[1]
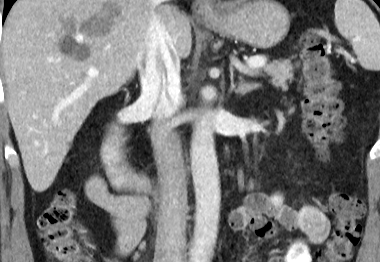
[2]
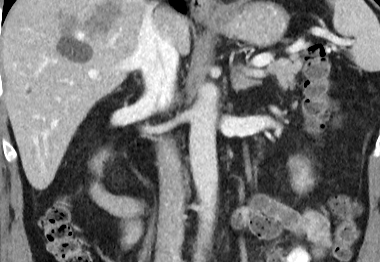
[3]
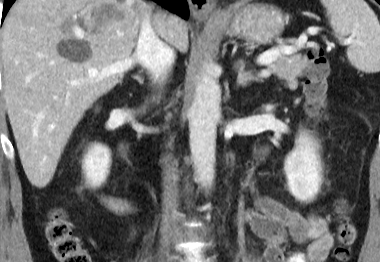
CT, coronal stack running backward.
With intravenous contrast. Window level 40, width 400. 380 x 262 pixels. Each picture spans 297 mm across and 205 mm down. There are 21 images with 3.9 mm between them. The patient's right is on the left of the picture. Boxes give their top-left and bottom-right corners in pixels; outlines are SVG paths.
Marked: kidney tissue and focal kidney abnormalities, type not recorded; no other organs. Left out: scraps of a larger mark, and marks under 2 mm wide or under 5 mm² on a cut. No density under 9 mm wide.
Left kidney: first seen on image 2. Right kidney: first seen on image 3. The right kidney shows a lesion that goes on past image 3.
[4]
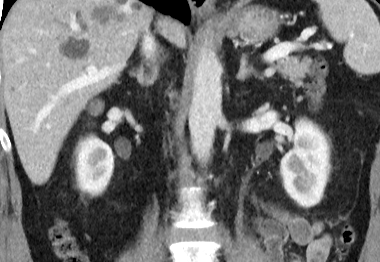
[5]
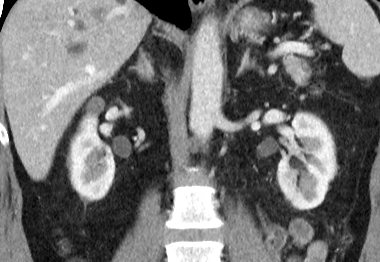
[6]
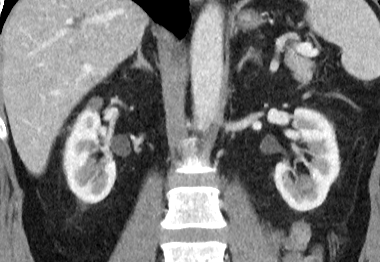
Image 6: right kidney x1=63 y1=109 x2=118 y2=207 and left kidney x1=272 y1=106 x2=341 y2=215. The right kidney shows a lesion that goes on past image 6.
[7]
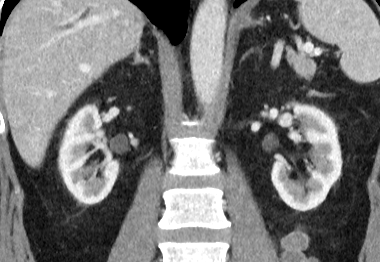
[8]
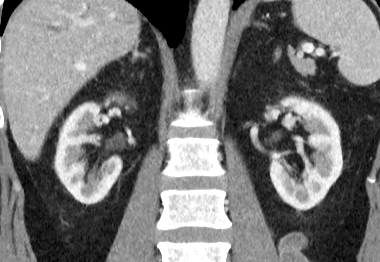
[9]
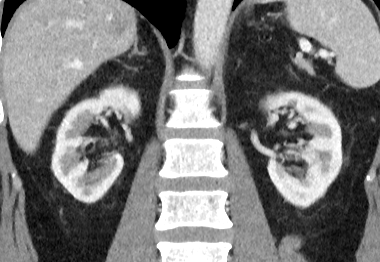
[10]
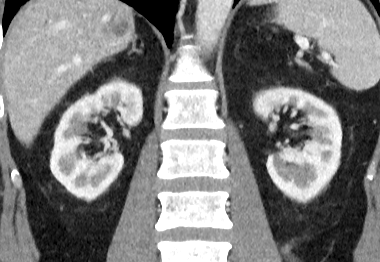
Image 7: right kidney x1=57 y1=103 x2=121 y2=208 and left kidney x1=269 y1=101 x2=344 y2=215. Lesion of the right kidney, anterior interpolar region, 18 x 14 mm, seen from image 3 to 7; on image 5 it is at x1=84 y1=96 x2=105 y2=118; mean about 45 HU, hypodense to the adjacent parenchyma (160 HU).
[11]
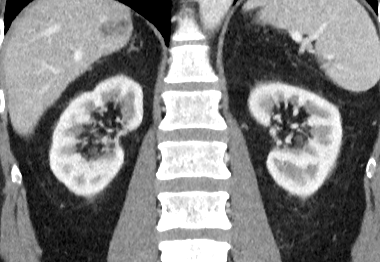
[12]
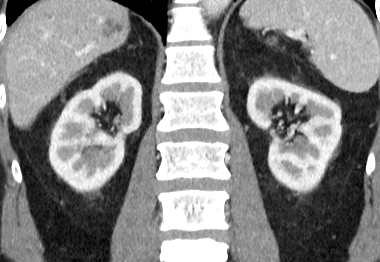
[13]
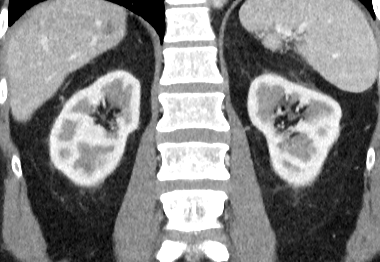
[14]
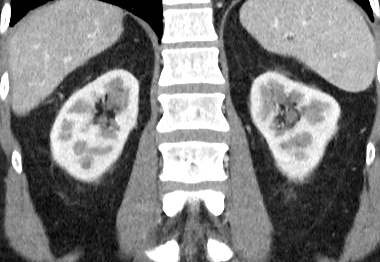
On image 11, right kidney x1=47 y1=74 x2=145 y2=199 and left kidney x1=247 y1=80 x2=344 y2=200. No lesion is marked on images 11 to 14.
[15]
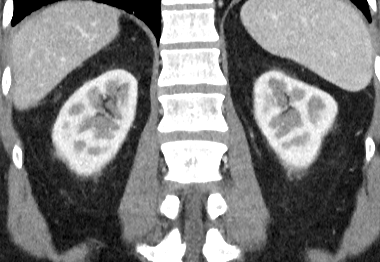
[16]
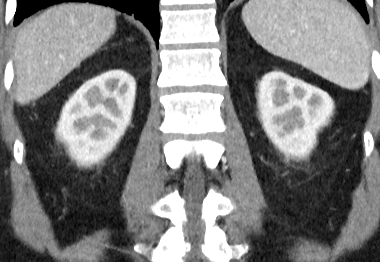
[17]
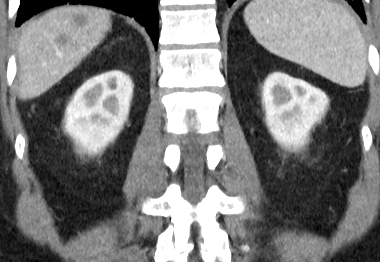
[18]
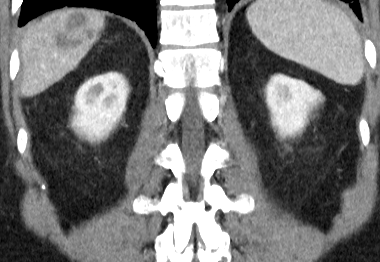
On image 17, right kidney x1=62 y1=68 x2=135 y2=159 and left kidney x1=260 y1=69 x2=331 y2=154. Images 15 to 18: no lesion recorded.
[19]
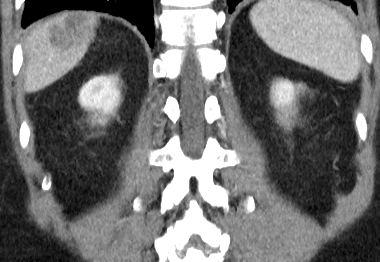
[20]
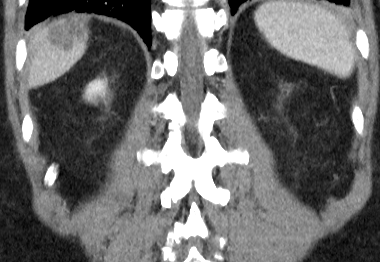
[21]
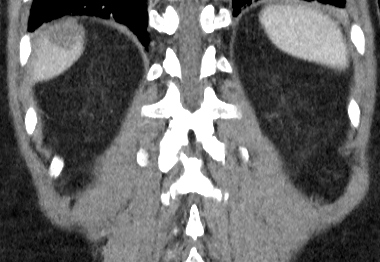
Image 20: right kidney x1=84 y1=78 x2=108 y2=101. Images 19 to 21: no lesion recorded. Left kidney: last seen on image 19. Right kidney: last seen on image 20.
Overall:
Right kidney: about 11.5 cm long, about 170 mL of kidney tissue, one marked lesion.
Left kidney: about 12 cm long, about 170 mL of kidney tissue, no marked lesions.